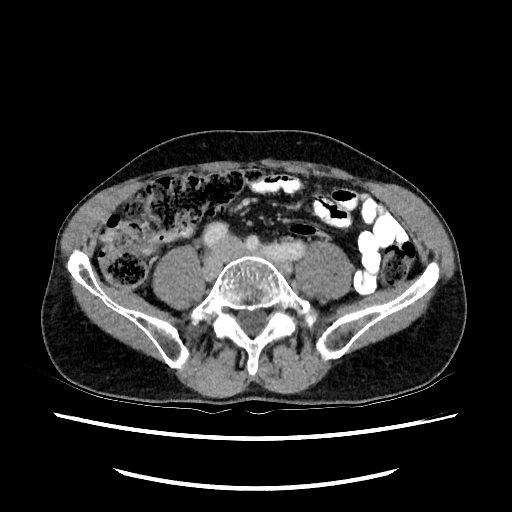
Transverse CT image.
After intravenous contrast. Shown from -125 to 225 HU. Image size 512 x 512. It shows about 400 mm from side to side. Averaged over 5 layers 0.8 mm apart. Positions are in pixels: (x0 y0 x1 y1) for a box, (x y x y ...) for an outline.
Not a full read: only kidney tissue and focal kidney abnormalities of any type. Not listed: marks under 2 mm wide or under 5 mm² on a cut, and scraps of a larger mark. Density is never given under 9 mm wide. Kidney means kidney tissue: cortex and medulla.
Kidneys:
The slice lies below the level of the kidneys, by roughly 6 cm; no kidney tissue is cut.